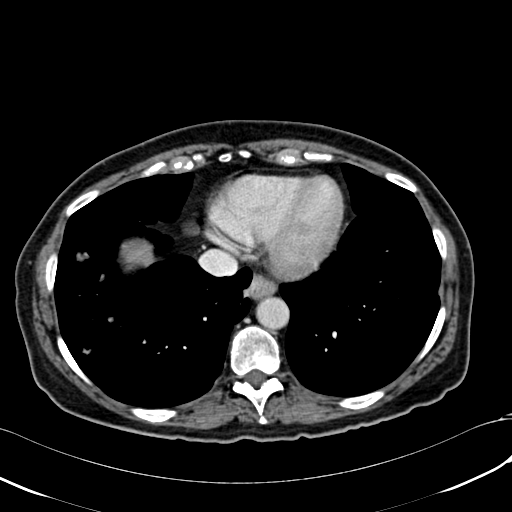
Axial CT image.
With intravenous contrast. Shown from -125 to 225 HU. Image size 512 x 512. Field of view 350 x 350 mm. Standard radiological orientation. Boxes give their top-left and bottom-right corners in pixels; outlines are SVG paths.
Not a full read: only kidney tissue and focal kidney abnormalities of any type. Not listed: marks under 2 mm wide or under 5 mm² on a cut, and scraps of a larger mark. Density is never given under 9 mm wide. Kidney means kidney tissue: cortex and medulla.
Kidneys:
The slice lies above the level of the kidneys, by about 7 cm; no kidney tissue is cut.